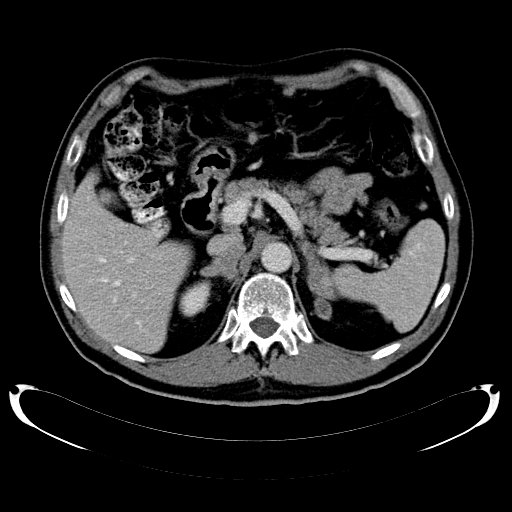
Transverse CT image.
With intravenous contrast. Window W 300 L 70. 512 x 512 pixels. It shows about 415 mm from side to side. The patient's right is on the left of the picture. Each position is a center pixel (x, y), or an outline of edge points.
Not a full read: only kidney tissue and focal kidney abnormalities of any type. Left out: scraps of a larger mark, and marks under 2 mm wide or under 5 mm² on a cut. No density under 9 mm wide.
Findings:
Right kidney tissue: outline (201, 284) (206, 284) (209, 287) (209, 295) (206, 298) (204, 307) (200, 308) (199, 310) (194, 313) (186, 313) (183, 308) (183, 299) (186, 292) (191, 289) (192, 287) (198, 286); the slice crosses its upper pole. This cut lies at the very end of the left kidney.
No abnormality is recorded in the right kidney on this cut.